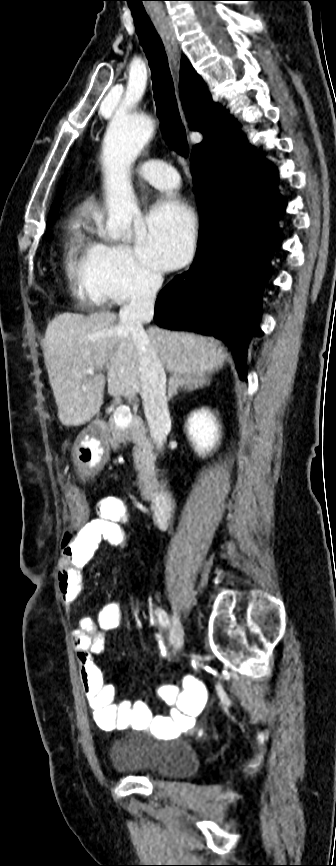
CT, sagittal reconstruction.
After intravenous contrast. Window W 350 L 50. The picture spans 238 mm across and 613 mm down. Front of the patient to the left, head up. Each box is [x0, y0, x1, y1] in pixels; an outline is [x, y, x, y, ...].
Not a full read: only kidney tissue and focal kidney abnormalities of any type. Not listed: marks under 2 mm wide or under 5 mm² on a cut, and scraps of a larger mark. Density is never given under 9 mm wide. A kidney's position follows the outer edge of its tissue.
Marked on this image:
Right kidney [185, 407, 224, 458].
No lesion is recorded in the right kidney on this cut.